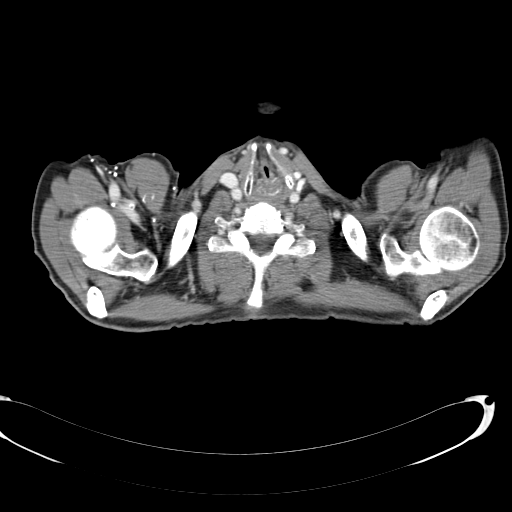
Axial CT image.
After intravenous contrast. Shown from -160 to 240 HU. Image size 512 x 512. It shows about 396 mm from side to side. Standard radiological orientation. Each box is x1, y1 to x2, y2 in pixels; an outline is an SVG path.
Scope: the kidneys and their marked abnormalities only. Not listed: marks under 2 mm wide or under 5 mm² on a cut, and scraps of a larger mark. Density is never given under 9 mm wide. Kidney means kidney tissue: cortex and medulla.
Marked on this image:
No kidney is on this slice, which lies about 28 cm above the level of the kidney.